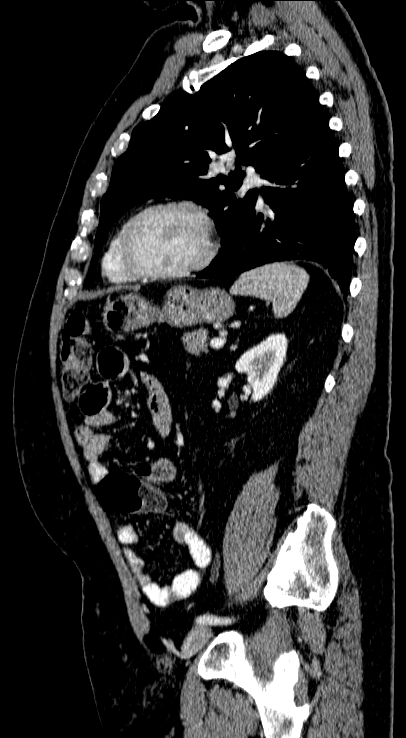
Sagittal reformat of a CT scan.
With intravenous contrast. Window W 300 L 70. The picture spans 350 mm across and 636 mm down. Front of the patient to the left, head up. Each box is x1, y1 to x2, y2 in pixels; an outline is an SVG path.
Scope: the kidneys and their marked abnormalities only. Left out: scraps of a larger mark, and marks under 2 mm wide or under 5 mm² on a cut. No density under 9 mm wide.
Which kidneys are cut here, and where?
Left kidney x1=234 y1=331 x2=289 y2=403.
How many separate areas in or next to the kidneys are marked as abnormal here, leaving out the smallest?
None.
No focal abnormality is marked in the left kidney on this image.